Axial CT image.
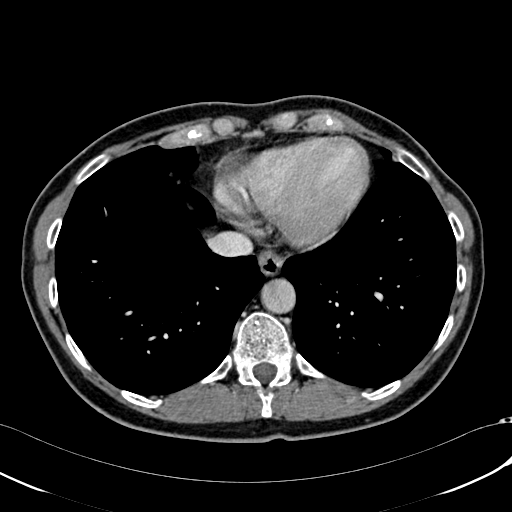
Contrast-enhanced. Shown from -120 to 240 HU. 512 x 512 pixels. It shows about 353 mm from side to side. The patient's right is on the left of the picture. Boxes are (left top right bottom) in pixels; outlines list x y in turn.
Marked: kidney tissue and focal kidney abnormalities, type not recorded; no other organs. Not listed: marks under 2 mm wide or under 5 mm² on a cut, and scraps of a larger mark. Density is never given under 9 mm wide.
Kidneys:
No kidney is on this slice, which lies roughly 5 cm above the level of the kidneys.